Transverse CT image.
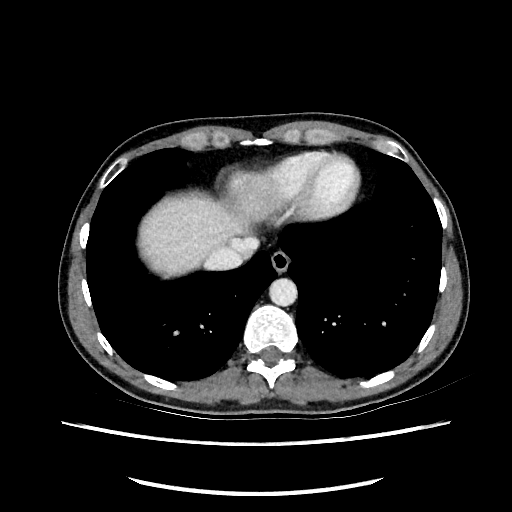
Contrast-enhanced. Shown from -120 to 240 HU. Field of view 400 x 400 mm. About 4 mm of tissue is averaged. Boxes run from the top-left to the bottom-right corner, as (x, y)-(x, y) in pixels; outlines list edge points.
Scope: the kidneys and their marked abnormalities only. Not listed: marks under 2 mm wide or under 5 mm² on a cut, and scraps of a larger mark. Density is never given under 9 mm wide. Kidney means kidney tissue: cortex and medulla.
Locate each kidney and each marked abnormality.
This slice is roughly 6 cm above the level of the kidneys and shows no kidney.